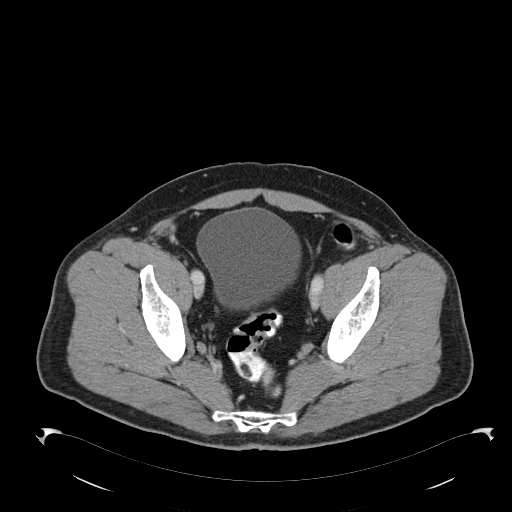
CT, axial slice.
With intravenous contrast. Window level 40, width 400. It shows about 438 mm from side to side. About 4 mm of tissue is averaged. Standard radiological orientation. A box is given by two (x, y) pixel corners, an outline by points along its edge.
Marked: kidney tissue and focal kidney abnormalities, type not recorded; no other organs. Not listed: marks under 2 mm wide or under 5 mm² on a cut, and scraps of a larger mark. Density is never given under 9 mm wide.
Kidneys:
No kidney is on this slice, which lies roughly 12 cm below the level of the kidneys.